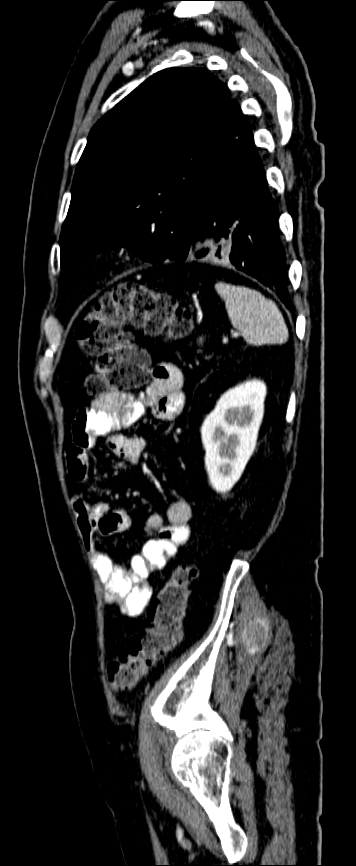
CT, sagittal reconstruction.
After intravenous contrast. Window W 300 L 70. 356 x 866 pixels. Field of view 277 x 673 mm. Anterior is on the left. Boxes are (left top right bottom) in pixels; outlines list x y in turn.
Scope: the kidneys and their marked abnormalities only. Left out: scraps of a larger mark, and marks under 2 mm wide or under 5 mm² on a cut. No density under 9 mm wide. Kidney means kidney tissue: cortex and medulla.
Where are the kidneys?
Left kidney tissue: (199 378 268 494).
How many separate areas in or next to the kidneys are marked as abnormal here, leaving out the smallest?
None.
No abnormality is recorded in the left kidney on this cut.